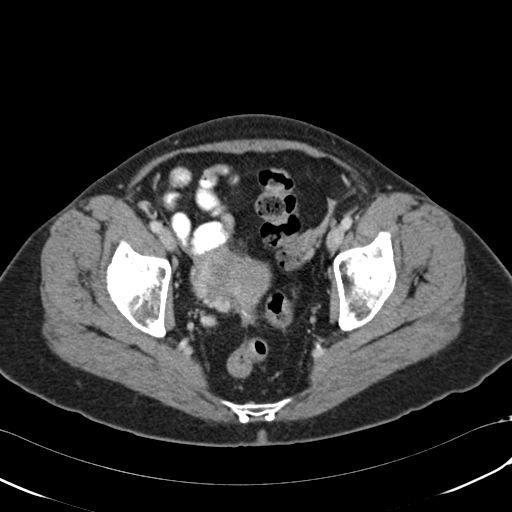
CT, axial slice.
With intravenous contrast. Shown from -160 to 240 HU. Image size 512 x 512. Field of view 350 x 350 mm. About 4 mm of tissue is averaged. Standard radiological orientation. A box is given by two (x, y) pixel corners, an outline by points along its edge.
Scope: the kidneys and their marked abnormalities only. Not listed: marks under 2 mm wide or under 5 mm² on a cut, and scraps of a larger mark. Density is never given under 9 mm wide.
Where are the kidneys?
No kidney is on this slice, which lies about 13 cm below the level of the kidneys.
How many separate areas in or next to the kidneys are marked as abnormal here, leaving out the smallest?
None.